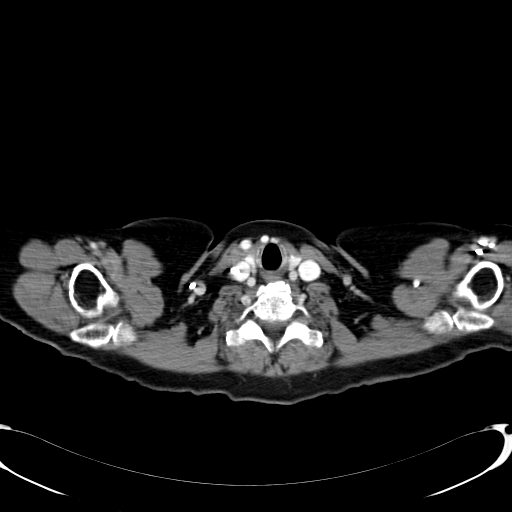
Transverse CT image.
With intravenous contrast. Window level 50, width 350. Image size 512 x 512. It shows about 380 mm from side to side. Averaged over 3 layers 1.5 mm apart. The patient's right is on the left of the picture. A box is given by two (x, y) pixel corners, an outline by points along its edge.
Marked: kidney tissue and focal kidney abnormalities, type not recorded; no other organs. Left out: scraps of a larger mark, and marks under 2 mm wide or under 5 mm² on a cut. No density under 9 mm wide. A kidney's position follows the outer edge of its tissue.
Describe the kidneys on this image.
No kidney is on this slice, which lies roughly 27 cm above the level of the kidneys.